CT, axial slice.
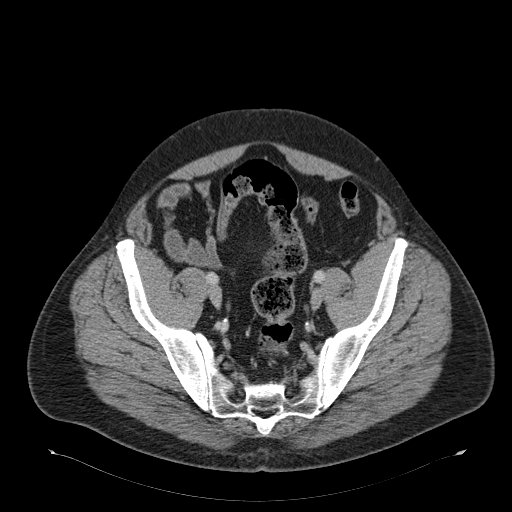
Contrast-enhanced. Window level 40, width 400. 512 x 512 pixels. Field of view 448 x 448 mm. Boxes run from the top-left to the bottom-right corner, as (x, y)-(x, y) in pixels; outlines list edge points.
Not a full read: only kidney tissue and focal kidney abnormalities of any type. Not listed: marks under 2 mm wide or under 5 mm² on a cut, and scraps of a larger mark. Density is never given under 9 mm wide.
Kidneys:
No kidney is on this slice, which lies roughly 13 cm below the level of the kidneys.